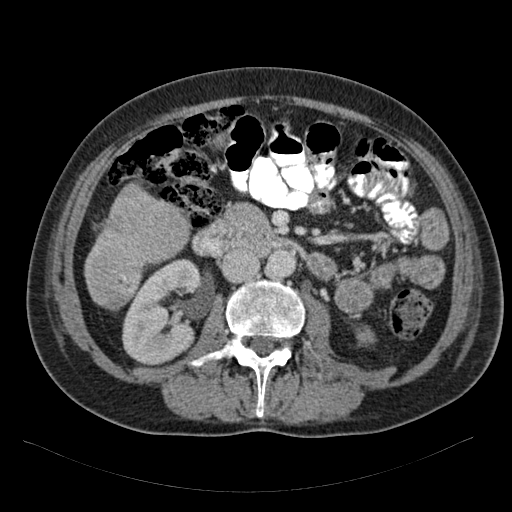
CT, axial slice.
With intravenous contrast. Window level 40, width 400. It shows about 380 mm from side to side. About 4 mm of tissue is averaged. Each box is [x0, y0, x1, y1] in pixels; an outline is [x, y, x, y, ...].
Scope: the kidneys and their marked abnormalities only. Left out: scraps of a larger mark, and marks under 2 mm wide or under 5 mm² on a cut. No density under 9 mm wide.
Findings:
Right kidney tissue: outline [174, 261, 190, 261, 189, 263, 192, 266, 194, 263, 194, 265, 198, 269, 199, 285, 195, 292, 192, 294, 185, 293, 180, 290, 175, 290, 164, 298, 163, 305, 166, 316, 164, 324, 168, 327, 165, 327, 164, 330, 167, 333, 170, 333, 174, 330, 172, 328, 174, 327, 172, 326, 188, 325, 194, 333, 194, 342, 191, 346, 185, 349, 179, 355, 162, 364, 141, 363, 125, 351, 123, 346, 123, 325, 125, 318, 132, 307, 136, 296, 140, 292, 141, 287, 142, 290, 144, 284, 145, 285, 155, 274, 173, 264, 175, 262], cut through its middle third. The left renal parenchyma is at [357, 326, 376, 345].
No focal abnormality is marked in either kidney on this image.